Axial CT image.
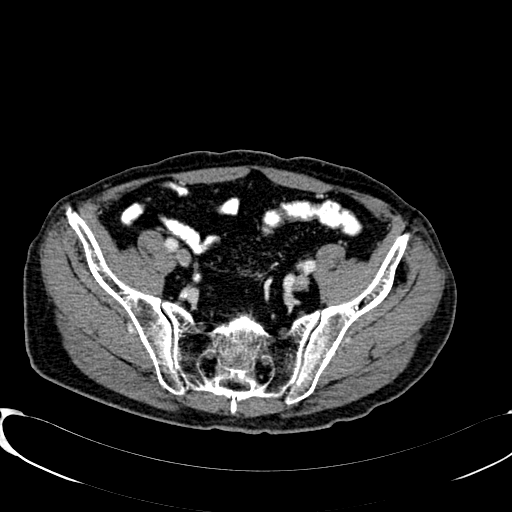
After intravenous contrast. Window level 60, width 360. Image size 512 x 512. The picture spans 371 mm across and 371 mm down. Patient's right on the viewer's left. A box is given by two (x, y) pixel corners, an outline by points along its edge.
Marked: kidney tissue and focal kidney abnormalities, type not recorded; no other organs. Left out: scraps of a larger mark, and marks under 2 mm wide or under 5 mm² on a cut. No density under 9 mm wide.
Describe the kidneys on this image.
This slice is about 11 cm below the level of the kidneys and shows no kidney.